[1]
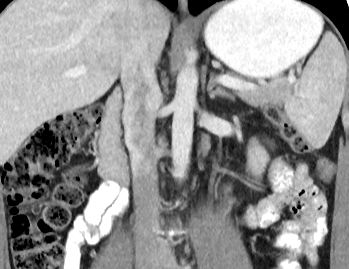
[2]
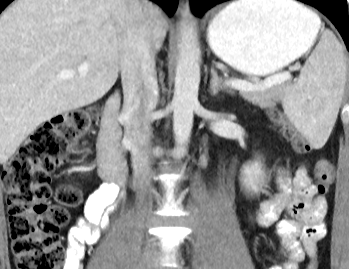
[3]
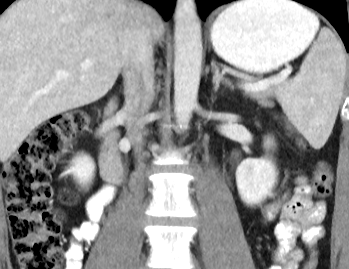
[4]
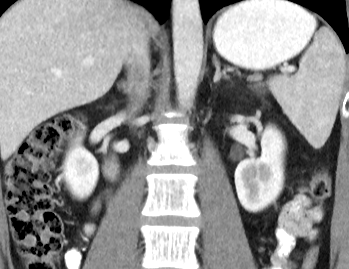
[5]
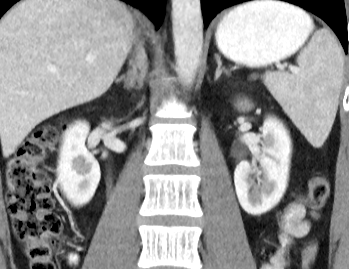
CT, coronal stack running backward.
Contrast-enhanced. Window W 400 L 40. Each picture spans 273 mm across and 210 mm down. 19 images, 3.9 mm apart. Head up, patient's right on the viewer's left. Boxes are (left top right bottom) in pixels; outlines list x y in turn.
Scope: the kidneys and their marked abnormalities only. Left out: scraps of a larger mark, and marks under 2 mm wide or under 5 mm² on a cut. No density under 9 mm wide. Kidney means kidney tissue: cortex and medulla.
Left kidney: first seen on image 2. The right kidney comes into view on image 3. Image 4: right kidney (62 130 101 200) and left kidney (233 123 287 215). Images 1 to 5: no lesion recorded.
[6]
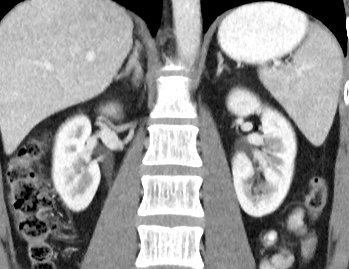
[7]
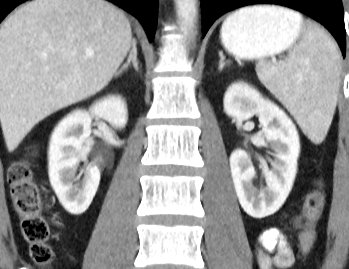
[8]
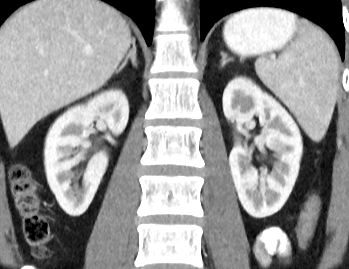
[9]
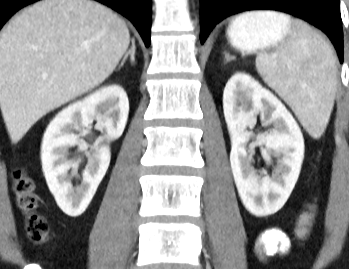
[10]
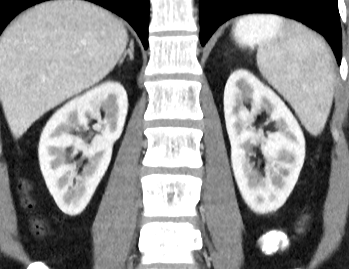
On image 6, left kidney (225 87 299 219). No lesion is marked on images 6 to 10.
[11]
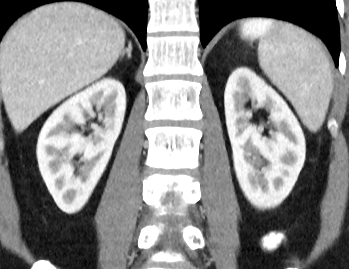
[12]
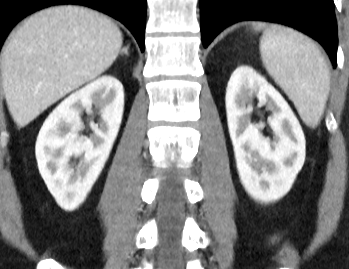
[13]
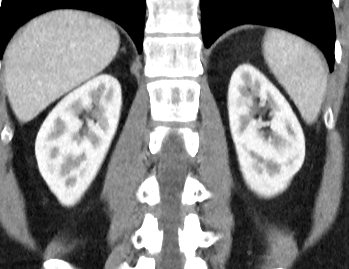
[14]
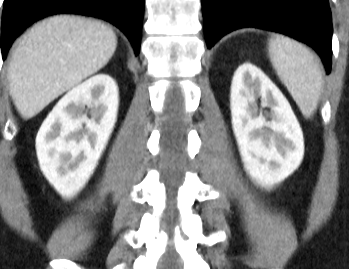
On image 11, right kidney (35 77 128 215) and left kidney (222 65 308 211). Images 11 to 14: no lesion recorded.
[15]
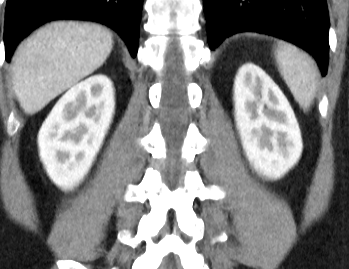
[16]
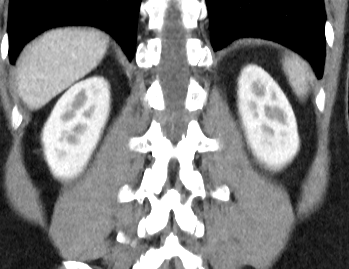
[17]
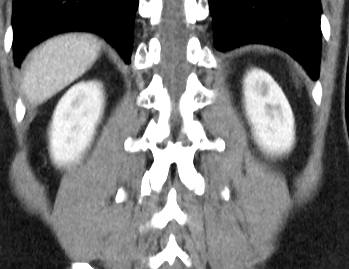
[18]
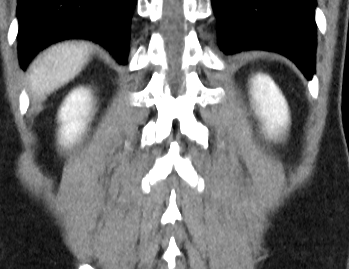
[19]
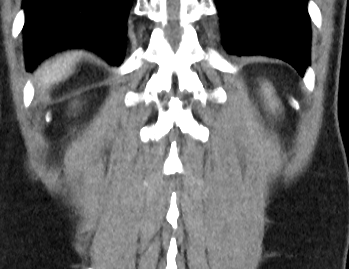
On image 17, right kidney (46 79 106 167) and left kidney (241 65 296 159). Images 15 to 19: no lesion recorded. Right kidney: last seen on image 18. Left kidney: last seen on image 19.
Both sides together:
Right kidney: about 11.5 cm long, about 170 mL of kidney tissue, no marked lesions.
Left kidney: about 12.5 cm long, about 190 mL of kidney tissue, no marked lesions.